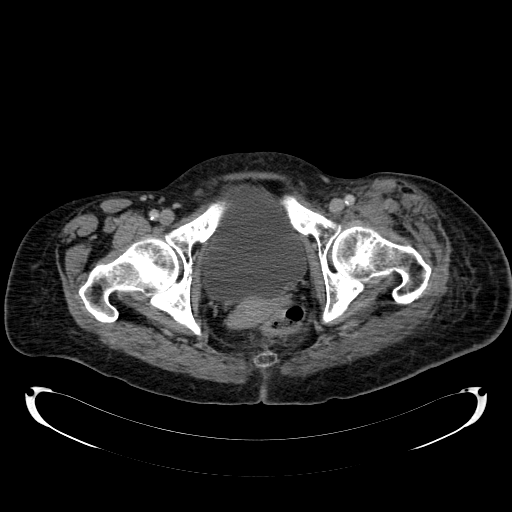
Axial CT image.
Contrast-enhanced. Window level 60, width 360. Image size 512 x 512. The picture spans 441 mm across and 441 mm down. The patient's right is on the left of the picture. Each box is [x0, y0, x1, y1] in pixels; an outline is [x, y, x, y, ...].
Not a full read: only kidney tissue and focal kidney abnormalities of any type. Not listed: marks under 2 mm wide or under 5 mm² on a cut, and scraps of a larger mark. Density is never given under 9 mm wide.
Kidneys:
No kidney is on this slice, which lies roughly 12 cm below the level of the kidneys.